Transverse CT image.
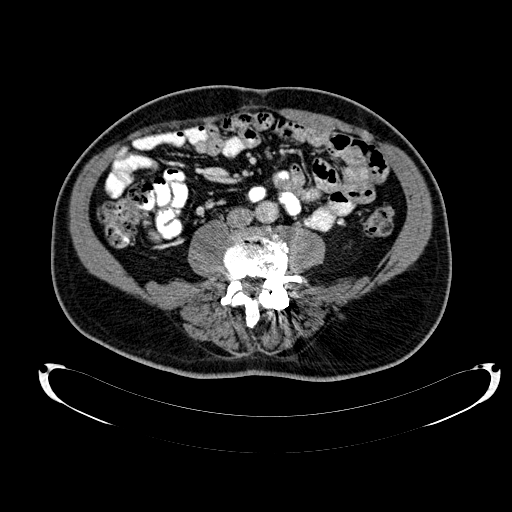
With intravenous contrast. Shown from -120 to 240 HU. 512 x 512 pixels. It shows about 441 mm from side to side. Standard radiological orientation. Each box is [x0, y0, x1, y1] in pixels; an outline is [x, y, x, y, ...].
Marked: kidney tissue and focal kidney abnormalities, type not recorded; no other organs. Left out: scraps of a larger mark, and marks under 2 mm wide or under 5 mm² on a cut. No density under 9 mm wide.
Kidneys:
The slice lies below the level of the kidneys, by less than 3 cm; no kidney tissue is cut.